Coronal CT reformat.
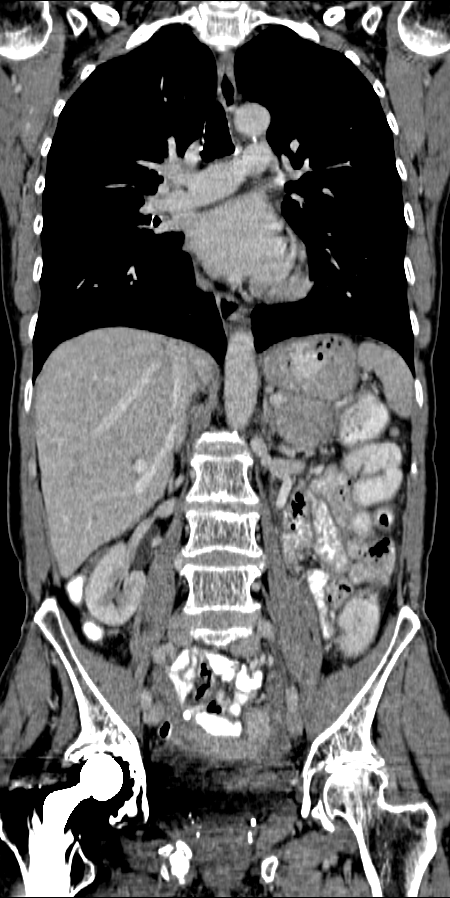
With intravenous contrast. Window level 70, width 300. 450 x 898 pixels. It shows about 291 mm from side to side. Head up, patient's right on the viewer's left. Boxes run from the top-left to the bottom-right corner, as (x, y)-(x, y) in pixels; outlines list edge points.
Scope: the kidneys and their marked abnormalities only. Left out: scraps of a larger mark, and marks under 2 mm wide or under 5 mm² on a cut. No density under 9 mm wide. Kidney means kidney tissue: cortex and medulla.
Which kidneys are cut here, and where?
The right renal parenchyma is at (86, 541)-(147, 628). No left kidney on this image.
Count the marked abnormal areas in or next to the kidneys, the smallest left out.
None.
No abnormality is recorded in the right kidney on this cut.